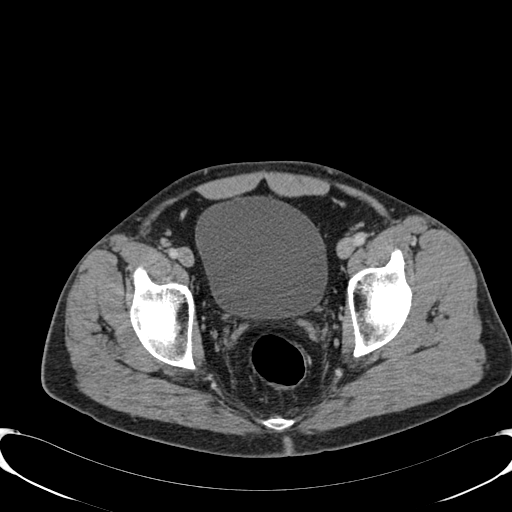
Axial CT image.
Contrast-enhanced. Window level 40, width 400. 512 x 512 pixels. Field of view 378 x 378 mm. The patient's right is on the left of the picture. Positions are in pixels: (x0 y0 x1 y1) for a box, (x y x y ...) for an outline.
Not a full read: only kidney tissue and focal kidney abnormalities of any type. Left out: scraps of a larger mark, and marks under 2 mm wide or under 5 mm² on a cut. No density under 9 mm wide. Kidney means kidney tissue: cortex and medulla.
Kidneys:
No kidney is on this slice, which lies about 12 cm below the level of the kidney.